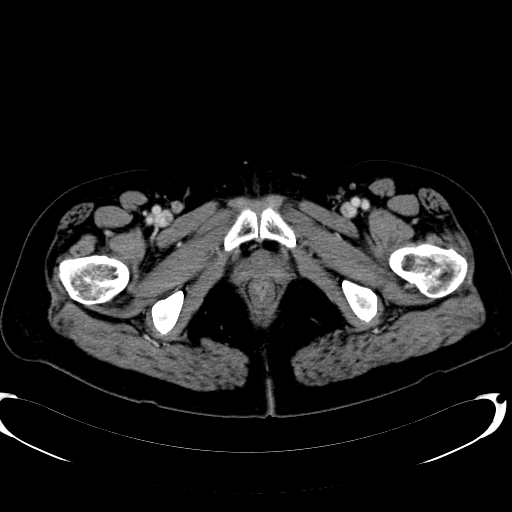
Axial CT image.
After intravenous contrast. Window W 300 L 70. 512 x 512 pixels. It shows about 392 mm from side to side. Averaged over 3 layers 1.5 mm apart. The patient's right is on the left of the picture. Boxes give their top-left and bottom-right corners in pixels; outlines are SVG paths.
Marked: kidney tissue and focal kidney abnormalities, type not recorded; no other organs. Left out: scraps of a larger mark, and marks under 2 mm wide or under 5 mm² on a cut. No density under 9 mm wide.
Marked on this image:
This slice is about 20 cm below the level of the kidneys and shows no kidney.